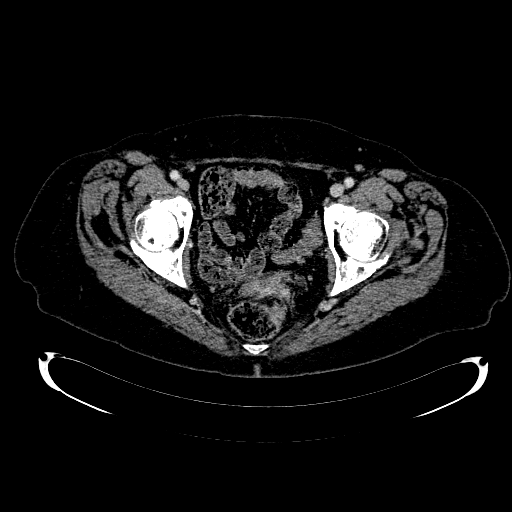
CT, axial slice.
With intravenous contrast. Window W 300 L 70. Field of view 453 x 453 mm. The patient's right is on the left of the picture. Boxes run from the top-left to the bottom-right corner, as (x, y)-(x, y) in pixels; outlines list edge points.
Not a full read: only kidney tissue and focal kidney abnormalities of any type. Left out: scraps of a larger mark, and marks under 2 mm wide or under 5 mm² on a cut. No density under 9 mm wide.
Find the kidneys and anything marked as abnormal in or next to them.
This slice is about 14 cm below the level of the kidneys and shows no kidney.